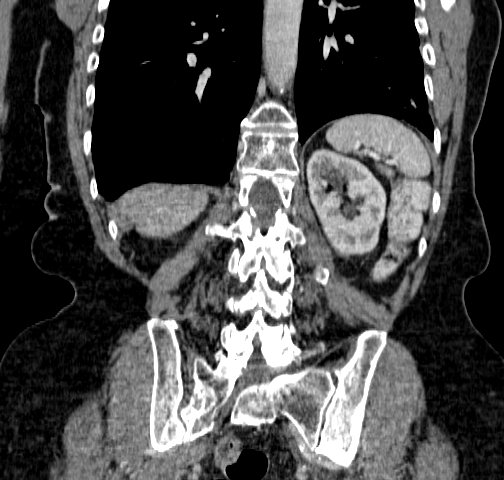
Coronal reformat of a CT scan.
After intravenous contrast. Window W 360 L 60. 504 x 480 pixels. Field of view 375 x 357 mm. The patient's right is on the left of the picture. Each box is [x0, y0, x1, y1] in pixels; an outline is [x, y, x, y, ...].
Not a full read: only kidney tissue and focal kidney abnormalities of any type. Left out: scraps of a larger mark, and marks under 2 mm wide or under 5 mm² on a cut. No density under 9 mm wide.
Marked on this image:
The right kidney is not seen on this cut. Left kidney tissue: [305, 145, 388, 254].
No focal abnormality is marked in the left kidney on this image.